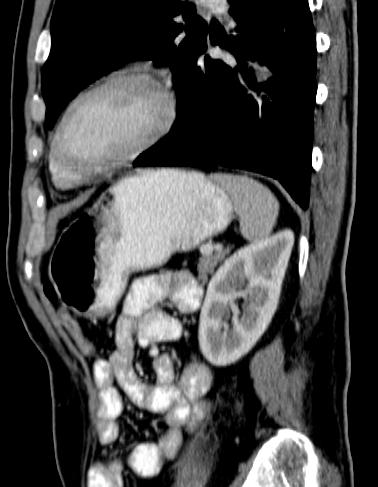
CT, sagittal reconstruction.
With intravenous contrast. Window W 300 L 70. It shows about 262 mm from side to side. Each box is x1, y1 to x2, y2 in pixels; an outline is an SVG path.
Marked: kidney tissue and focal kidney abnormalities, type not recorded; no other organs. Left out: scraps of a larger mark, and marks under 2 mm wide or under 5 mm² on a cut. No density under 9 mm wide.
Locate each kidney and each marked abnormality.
Left kidney tissue: outline M286 229L292 230L294 235V242L286 265L278 303L274 315L263 334L249 351L240 359L225 368L216 367L207 359L202 352L198 338V330L201 320V310L206 300L208 286L217 271L229 258L241 248L251 242L264 239L276 232Z.
The left kidney shows no marked focal lesion here.